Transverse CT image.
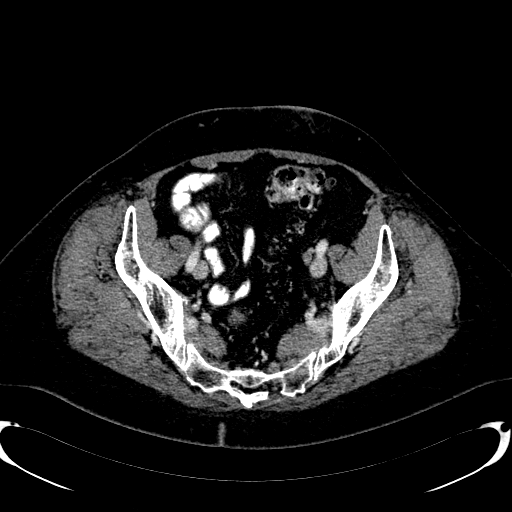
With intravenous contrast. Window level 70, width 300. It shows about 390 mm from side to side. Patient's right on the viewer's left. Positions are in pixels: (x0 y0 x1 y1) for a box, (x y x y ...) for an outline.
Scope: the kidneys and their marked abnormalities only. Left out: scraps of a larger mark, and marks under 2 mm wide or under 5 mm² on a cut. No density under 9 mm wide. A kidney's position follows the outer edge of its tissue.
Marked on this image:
The slice lies below the level of the kidney, by about 10 cm; no kidney tissue is cut.